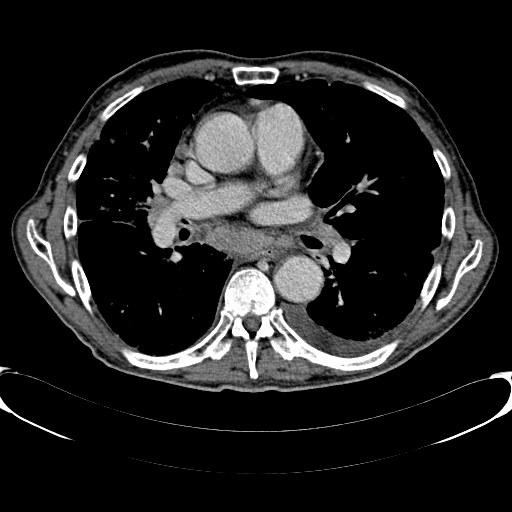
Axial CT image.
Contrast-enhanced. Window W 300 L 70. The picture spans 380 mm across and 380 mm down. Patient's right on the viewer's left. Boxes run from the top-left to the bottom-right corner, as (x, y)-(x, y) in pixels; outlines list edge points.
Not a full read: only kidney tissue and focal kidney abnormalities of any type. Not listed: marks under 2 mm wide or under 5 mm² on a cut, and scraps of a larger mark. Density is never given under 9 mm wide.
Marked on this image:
No kidney is on this slice, which lies roughly 12 cm above the level of the kidneys.